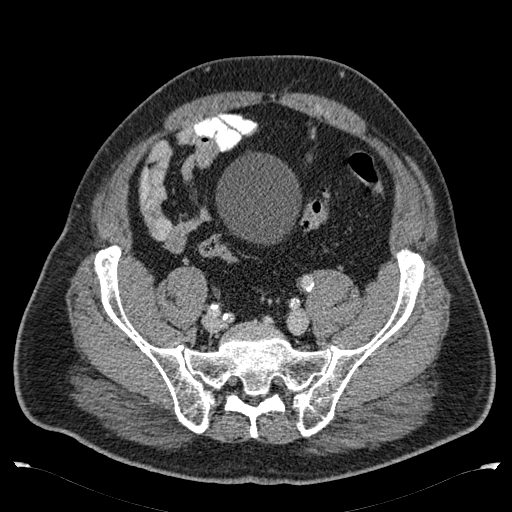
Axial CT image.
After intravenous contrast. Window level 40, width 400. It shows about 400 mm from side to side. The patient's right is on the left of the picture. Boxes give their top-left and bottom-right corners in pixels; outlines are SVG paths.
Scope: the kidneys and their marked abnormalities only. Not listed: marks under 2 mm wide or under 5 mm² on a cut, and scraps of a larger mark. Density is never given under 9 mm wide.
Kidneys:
This slice is about 9 cm below the level of the kidneys and shows no kidney.